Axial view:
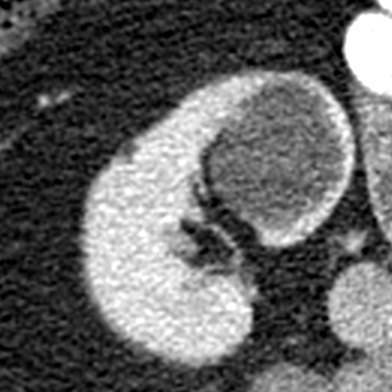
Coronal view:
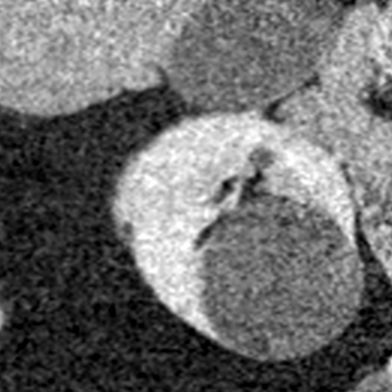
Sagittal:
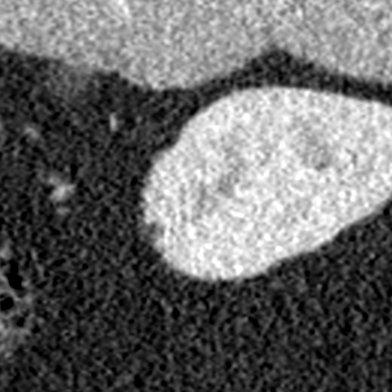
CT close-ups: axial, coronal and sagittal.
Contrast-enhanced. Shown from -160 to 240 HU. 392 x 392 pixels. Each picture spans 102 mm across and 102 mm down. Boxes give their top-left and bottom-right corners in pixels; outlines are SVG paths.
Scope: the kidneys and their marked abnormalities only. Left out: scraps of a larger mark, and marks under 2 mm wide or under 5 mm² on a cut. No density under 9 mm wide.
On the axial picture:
Right kidney tissue: outline M274 70L292 71L305 75L331 90L355 137V175L352 184L334 211L303 239L291 245H277L259 235L250 226L251 222H271L297 216L319 198L331 183L337 170L339 147L324 108L309 93L301 89L291 86H275L259 92L247 101L224 129L214 150L212 160H203L200 174L191 186L189 211L182 218L179 226L181 241L175 252L184 258L185 265L195 275H201L204 278L237 279L247 298L250 313L249 328L237 347L222 358L207 363H182L170 359L167 354L145 350L119 332L114 324L107 319L100 304L96 286L92 284L88 274L85 230L92 187L117 159L123 163L131 164L133 162V147L146 132L152 131L160 123V120L167 119L177 112L183 103L195 93L223 78L242 72Z.
| Finding | Site and notes | Size | Density | Location |
|---|---|---|---|---|
| focal lesion, right kidney | anterolateral part | 6 by 4 mm | - | x1=119 y1=139 x2=135 y2=166 |
| focal lesion, right kidney | anteromedial part | 37 by 31 mm | average density 10 HU, darker than the nearby kidney tissue (about 150 HU) | x1=209 y1=84 x2=341 y2=224 |
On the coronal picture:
Right kidney tissue: outline M221 115H245L284 126L302 135L319 148L345 178L352 195L358 255L354 257L351 254L332 221L295 204L291 200V196L280 184L269 162L255 163L240 177L229 180L215 199L216 210L224 215V220L204 245L199 268L200 304L210 328L209 332H205L182 317L158 295L132 247L133 228L128 220L119 216L118 202L119 193L131 168L161 139L193 121Z.
| Finding | Site and notes | Size | Density | Location |
|---|---|---|---|---|
| focal lesion, right kidney | lateral part | 7 by 4 mm | - | x1=118 y1=217 x2=136 y2=247 |
| focal lesion, right kidney | medial part | 43 by 42 mm | - | outline M252 198L287 199L329 218L335 223L361 266V299L337 334L288 360H255L218 339L211 333L200 306L199 265L202 247L222 220Z |
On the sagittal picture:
Right kidney x1=140 y1=84 x2=391 y2=283.
| Finding | Site and notes | Size | Density | Location |
|---|---|---|---|---|
| focal lesion, right kidney | anterior part | 6 by 6 mm | - | x1=139 y1=218 x2=166 y2=246 |
The focal lesion at x1=119 y1=139 x2=135 y2=166 (axial), x1=118 y1=217 x2=136 y2=247 (coronal) and x1=139 y1=218 x2=166 y2=246 (sagittal) is one and the same: right kidney, transverse 4 mm, AP 6 mm, craniocaudal 7 mm.